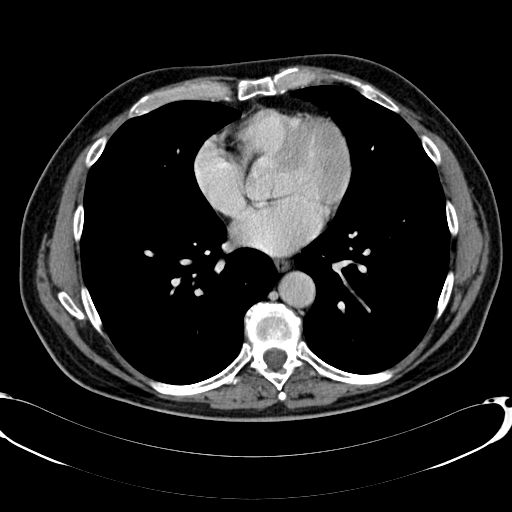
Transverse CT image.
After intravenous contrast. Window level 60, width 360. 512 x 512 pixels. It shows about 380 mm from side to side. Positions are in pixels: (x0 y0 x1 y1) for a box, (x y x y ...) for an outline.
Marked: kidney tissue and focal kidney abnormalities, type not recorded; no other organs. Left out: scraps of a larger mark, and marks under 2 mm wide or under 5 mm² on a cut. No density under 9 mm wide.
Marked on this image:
This slice is about 8 cm above the level of the kidneys and shows no kidney.